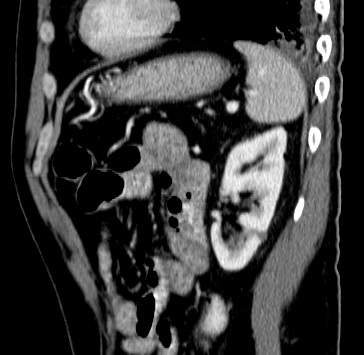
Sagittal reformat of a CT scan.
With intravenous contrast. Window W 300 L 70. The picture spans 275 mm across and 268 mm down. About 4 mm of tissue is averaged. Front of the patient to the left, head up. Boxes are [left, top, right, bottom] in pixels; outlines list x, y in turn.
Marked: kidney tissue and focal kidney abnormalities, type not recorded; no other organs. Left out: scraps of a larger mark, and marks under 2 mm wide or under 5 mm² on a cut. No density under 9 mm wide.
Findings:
The left renal parenchyma is at [208, 125, 289, 274].
Focal lesion of the left kidney, posterior lower pole, 10 x 8 mm, at [255, 230, 267, 243].